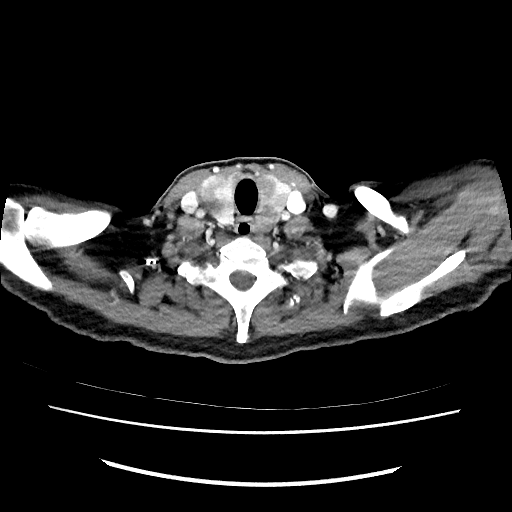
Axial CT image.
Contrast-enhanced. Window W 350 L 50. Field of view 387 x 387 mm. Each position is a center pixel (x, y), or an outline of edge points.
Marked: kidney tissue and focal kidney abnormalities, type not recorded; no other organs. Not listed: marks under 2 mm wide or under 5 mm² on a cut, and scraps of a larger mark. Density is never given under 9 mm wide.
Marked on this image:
No kidney is on this slice, which lies roughly 29 cm above the level of the kidney.